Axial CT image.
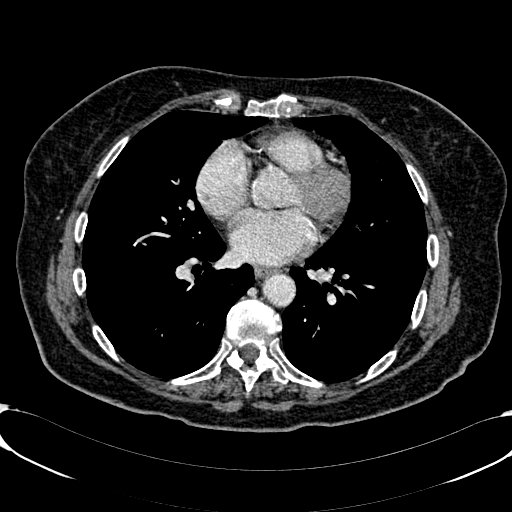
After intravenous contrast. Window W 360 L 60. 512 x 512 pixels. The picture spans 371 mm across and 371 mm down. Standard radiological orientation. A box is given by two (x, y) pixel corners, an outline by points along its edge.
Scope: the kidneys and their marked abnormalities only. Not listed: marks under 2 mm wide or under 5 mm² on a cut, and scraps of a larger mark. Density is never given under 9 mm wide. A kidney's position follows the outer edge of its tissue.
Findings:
The slice lies above the level of the kidneys, by roughly 9 cm; no kidney tissue is cut.